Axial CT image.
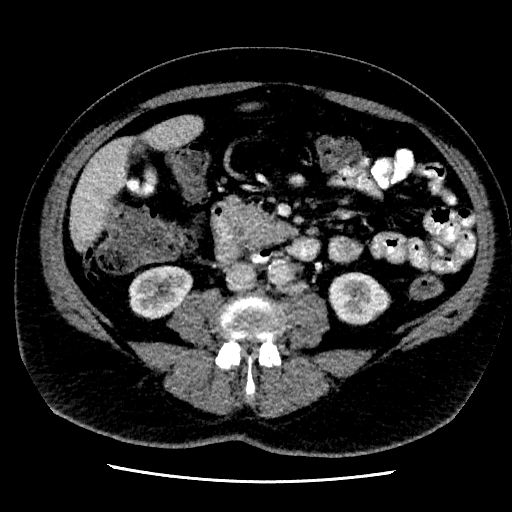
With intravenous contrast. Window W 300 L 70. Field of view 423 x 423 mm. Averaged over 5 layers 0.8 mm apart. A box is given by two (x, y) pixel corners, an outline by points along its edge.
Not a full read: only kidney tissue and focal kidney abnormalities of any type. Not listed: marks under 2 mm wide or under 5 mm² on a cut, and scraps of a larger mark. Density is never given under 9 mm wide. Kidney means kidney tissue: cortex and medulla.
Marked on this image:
Right kidney (128, 265)-(195, 320), cut through its lower third. The left renal parenchyma is at (328, 271)-(393, 326), cut through its lower third.
No focal abnormality is marked in either kidney on this image.